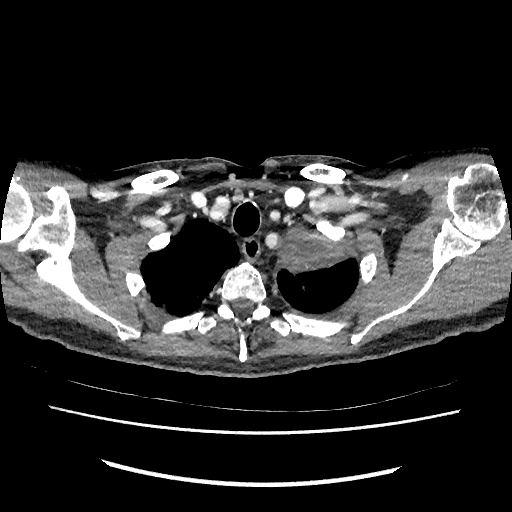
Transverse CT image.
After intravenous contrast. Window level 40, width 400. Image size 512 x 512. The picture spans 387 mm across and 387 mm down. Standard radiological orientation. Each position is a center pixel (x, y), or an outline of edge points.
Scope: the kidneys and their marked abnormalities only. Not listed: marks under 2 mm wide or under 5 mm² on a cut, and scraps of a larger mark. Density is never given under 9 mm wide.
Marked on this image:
The slice lies above the level of the kidney, by about 26 cm; no kidney tissue is cut.